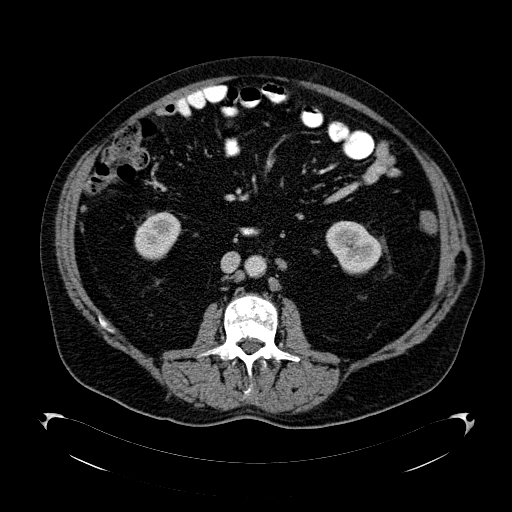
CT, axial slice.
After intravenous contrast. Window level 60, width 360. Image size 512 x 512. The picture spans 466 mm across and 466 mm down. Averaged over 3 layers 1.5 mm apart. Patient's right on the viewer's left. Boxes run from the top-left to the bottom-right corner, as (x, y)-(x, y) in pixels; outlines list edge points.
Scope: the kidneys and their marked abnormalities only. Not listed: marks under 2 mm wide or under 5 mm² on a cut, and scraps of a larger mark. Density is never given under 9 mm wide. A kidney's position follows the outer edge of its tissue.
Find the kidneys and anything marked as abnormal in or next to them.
Right kidney (133, 210)-(184, 262). Left kidney (324, 219)-(384, 277).
The left kidney shows no marked lesion here.